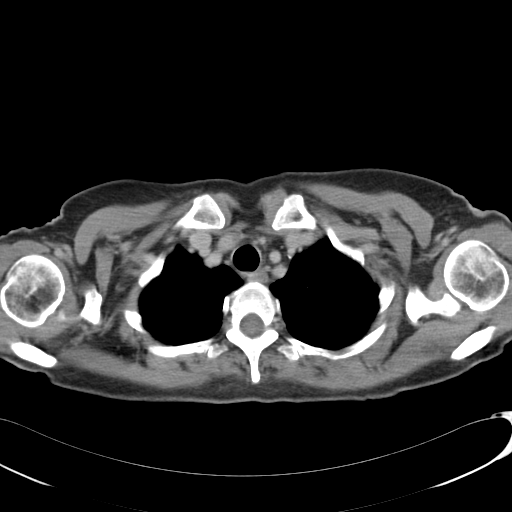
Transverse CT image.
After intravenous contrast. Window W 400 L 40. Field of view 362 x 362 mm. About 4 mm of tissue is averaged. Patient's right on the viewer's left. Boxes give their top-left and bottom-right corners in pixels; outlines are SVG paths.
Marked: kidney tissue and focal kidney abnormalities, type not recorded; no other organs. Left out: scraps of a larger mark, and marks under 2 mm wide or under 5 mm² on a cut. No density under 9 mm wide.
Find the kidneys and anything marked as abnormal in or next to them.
No kidney is on this slice, which lies about 20 cm above the level of the kidneys.